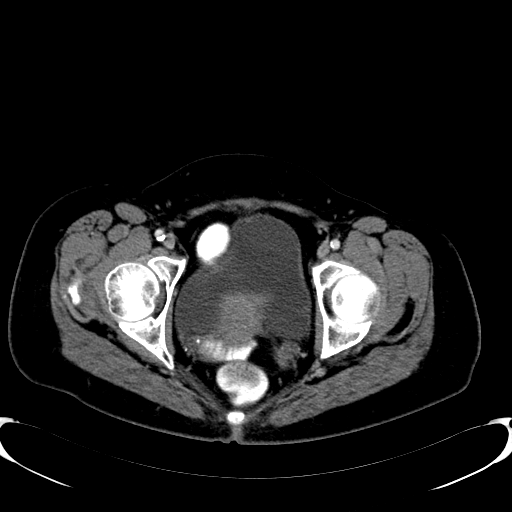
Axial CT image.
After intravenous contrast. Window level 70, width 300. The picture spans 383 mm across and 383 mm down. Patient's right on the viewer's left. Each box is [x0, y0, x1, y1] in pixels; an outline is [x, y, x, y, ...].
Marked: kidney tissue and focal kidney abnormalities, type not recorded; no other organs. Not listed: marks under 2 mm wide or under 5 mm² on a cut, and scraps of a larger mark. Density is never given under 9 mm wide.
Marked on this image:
The slice lies below the level of the kidneys, by roughly 15 cm; no kidney tissue is cut.